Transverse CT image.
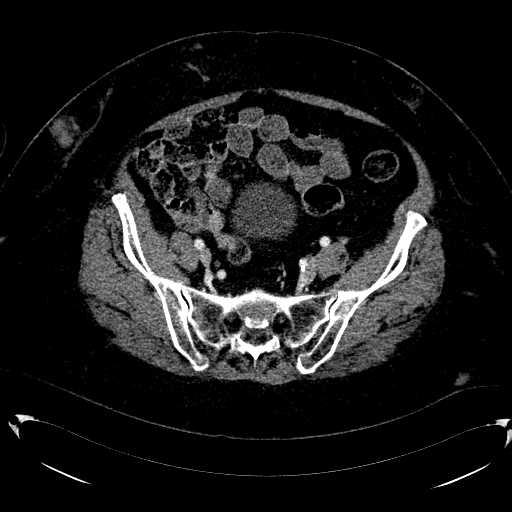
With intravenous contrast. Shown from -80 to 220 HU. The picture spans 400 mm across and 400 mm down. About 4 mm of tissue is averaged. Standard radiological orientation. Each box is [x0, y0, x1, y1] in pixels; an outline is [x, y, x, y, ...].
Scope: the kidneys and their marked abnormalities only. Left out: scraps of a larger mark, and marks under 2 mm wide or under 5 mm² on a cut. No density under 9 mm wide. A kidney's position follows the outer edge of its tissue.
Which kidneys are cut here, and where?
This slice is roughly 6 cm below the level of the kidneys and shows no kidney.
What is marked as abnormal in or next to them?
None.